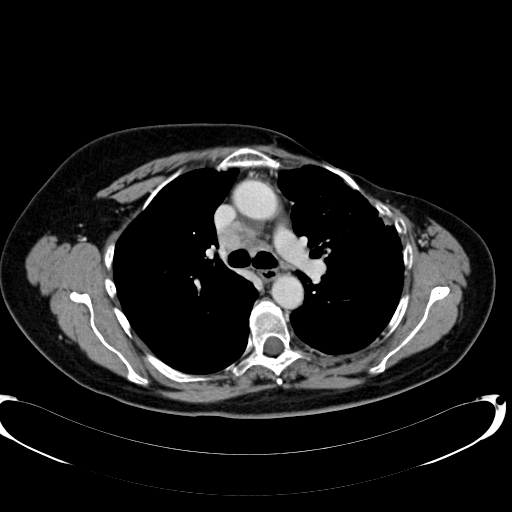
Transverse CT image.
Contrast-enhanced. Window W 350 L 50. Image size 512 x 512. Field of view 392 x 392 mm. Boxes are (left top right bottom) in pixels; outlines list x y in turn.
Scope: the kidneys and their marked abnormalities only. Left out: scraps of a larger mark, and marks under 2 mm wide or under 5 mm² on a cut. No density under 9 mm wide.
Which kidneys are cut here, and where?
The slice lies above the level of the kidneys, by roughly 18 cm; no kidney tissue is cut.
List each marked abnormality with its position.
None.